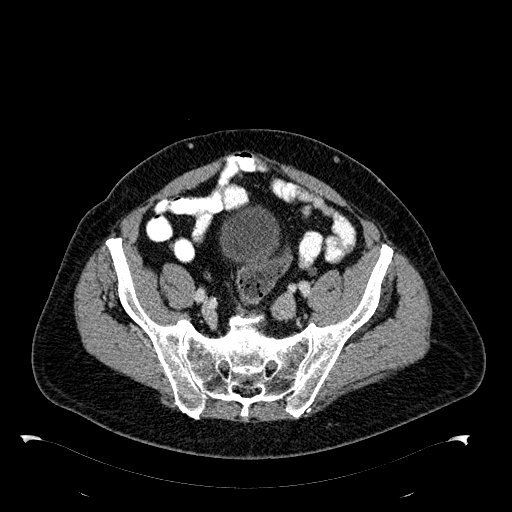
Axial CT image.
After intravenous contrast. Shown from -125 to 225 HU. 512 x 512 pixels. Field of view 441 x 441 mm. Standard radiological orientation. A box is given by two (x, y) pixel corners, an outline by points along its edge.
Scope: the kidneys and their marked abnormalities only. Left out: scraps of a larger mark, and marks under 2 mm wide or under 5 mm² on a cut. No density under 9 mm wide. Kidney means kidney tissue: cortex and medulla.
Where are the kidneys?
No kidney is on this slice, which lies about 11 cm below the level of the kidneys.
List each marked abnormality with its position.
None.